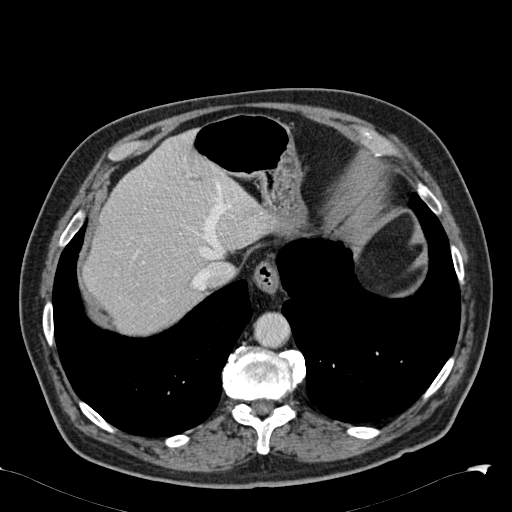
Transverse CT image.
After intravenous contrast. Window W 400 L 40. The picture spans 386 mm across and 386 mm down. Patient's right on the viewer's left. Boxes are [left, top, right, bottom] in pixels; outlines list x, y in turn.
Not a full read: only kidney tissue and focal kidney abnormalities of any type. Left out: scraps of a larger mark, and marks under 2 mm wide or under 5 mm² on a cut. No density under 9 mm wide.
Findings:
No kidney is on this slice, which lies about 7 cm above the level of the kidney.